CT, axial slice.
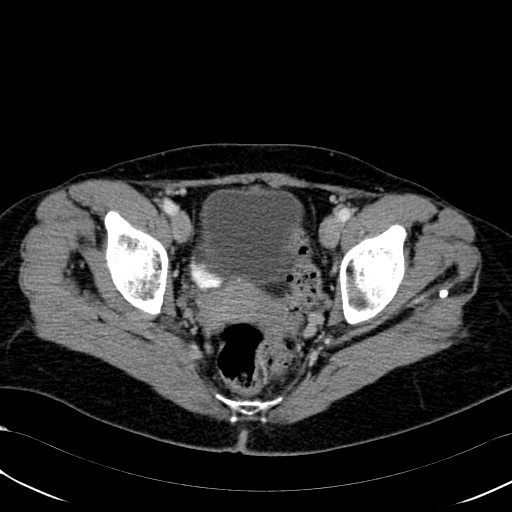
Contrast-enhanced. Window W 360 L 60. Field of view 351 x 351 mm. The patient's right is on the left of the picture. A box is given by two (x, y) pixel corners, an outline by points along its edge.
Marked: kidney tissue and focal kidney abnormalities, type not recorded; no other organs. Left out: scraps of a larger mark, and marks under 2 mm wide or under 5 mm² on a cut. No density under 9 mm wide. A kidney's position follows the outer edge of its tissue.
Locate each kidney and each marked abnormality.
This slice is about 15 cm below the level of the kidneys and shows no kidney.